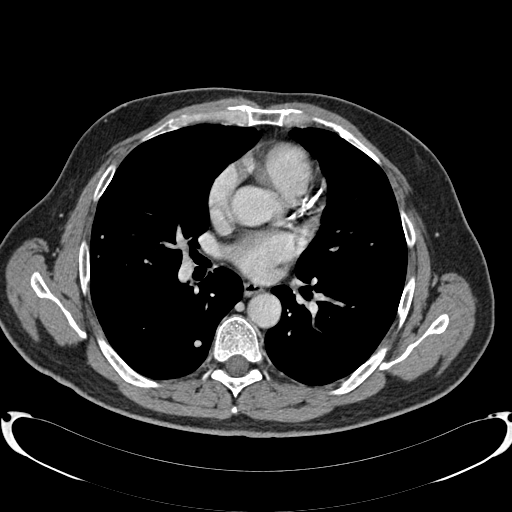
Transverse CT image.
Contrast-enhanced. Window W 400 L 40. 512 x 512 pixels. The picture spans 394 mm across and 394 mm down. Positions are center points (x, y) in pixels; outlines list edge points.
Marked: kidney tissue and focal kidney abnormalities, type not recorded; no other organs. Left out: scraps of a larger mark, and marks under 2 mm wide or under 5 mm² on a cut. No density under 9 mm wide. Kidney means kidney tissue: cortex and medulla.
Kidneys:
The slice lies above the level of the kidneys, by about 13 cm; no kidney tissue is cut.